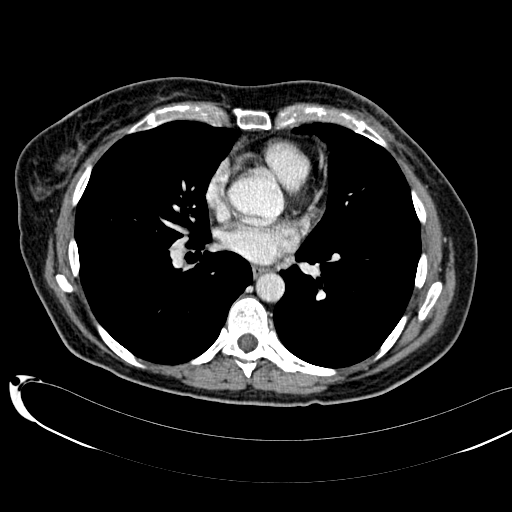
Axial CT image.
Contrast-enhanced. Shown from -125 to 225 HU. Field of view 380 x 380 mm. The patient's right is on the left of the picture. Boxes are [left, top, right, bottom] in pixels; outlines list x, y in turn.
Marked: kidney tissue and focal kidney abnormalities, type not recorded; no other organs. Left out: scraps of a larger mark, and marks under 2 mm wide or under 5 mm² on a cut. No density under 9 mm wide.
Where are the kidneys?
The slice lies above the level of the kidneys, by roughly 11 cm; no kidney tissue is cut.
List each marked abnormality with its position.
None.